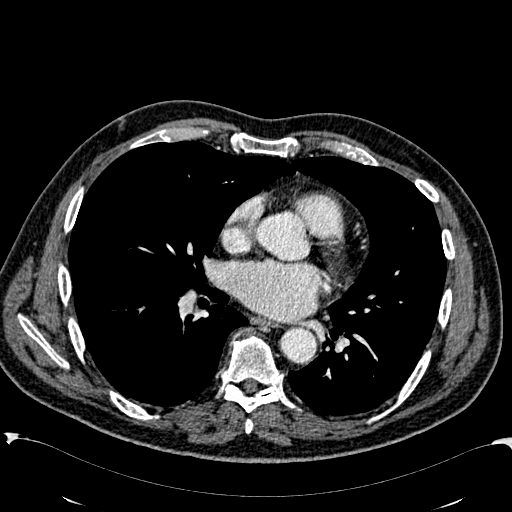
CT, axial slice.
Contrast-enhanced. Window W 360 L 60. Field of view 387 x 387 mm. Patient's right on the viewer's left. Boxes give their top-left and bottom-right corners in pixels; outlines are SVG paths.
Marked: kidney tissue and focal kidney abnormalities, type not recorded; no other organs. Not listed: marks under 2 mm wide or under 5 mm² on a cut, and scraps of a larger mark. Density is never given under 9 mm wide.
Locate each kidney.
No kidney is on this slice, which lies about 11 cm above the level of the kidneys.
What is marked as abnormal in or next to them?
None.